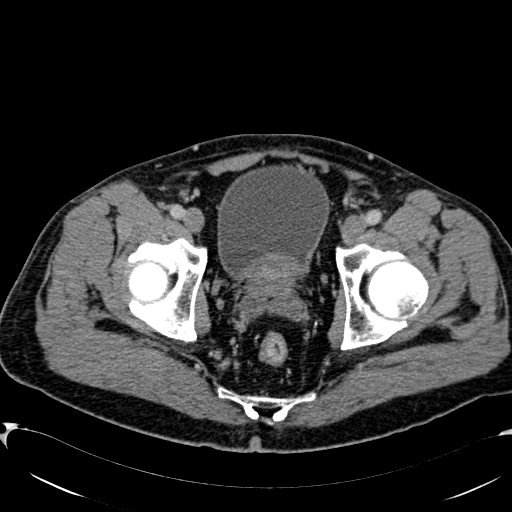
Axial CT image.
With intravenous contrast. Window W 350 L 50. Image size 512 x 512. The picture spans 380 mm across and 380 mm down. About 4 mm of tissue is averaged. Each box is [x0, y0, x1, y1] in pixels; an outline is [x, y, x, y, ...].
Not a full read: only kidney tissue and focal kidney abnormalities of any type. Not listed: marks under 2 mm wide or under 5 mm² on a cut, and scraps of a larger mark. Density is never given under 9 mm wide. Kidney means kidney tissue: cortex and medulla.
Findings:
No kidney is on this slice, which lies about 17 cm below the level of the kidney.